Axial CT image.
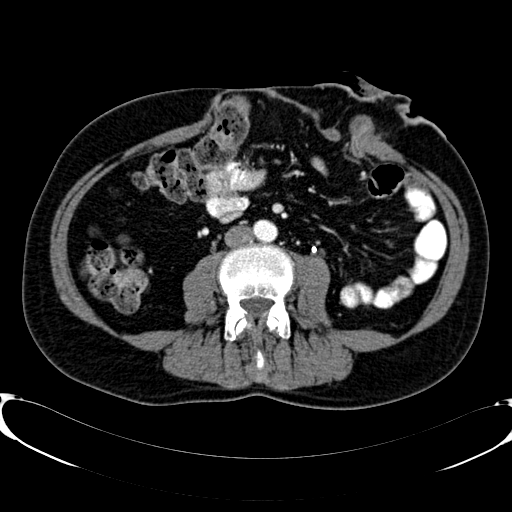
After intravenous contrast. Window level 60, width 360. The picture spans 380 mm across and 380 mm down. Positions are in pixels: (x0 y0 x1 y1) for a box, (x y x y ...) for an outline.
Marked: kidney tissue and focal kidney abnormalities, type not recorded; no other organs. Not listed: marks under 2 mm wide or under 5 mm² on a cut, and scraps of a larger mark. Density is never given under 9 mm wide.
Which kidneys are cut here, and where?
This slice is less than 3 cm below the level of the kidneys and shows no kidney.
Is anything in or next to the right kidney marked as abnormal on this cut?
No.
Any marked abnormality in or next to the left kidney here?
No.